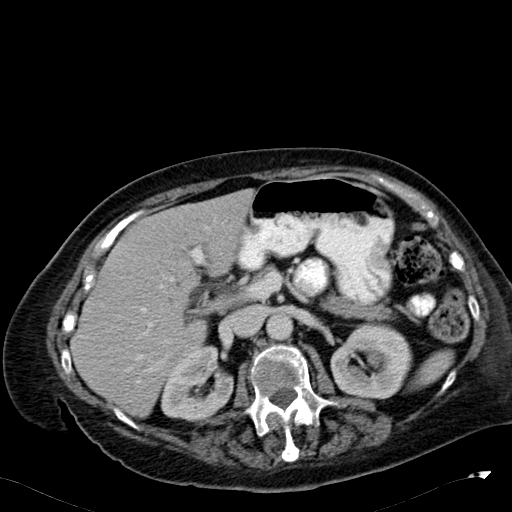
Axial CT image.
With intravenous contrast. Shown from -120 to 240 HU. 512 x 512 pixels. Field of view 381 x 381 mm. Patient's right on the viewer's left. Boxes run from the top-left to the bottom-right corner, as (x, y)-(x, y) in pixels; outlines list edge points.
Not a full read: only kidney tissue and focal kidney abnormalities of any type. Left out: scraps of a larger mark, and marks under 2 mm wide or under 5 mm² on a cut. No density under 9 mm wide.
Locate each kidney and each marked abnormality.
Right kidney tissue: (159, 344)-(236, 424), at the level of its interpolar region. Left kidney tissue: (328, 324)-(413, 401).
No focal abnormality is marked in either kidney on this image.